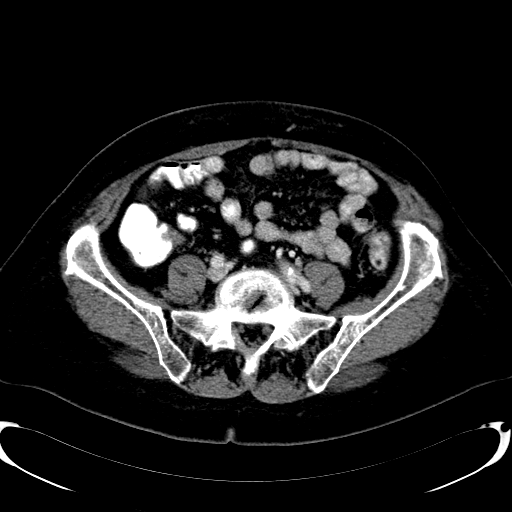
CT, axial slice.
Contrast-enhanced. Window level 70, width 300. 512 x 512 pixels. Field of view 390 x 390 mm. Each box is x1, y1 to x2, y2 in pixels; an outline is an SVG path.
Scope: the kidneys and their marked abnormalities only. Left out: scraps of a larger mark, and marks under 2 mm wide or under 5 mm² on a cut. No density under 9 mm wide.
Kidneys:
No kidney is on this slice, which lies roughly 5 cm below the level of the kidney.